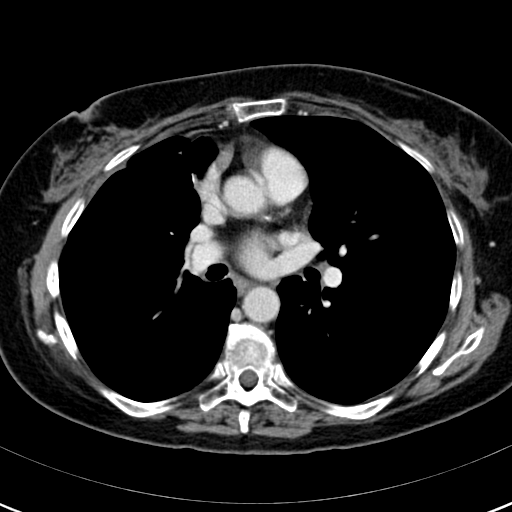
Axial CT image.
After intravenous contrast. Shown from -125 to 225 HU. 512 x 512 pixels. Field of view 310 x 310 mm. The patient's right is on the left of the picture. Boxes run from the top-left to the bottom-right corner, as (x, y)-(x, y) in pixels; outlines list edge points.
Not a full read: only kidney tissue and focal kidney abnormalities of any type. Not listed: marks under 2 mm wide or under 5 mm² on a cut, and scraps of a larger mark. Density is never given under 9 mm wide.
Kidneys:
The slice lies above the level of the kidneys, by about 12 cm; no kidney tissue is cut.